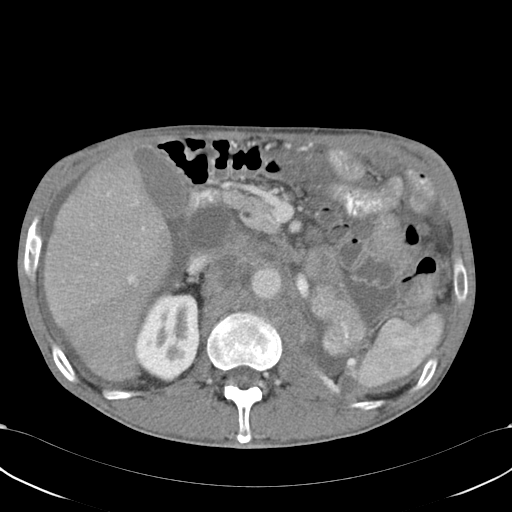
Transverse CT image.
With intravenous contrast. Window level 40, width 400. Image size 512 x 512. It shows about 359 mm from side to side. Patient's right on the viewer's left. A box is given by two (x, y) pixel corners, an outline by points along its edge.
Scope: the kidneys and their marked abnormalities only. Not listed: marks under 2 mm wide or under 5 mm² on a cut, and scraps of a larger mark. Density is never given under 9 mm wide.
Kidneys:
The right renal parenchyma is at (133, 295)-(202, 380), cut through its upper pole. The left kidney is not seen on this cut.
No focal lesion is recorded in the right kidney on this cut.